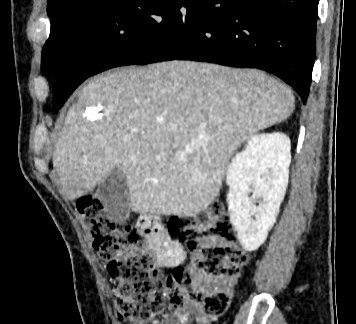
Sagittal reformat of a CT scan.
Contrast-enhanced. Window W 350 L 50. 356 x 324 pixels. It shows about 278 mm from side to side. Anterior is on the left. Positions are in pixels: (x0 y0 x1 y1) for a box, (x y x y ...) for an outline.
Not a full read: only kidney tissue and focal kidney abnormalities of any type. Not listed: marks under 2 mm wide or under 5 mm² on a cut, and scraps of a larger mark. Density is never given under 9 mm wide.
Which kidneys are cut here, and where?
Right kidney tissue: outline (270 132 280 133 291 141 291 162 289 166 288 185 285 190 284 198 279 208 276 219 264 240 255 251 246 252 242 248 235 235 234 226 232 222 232 215 230 213 230 206 228 203 228 190 230 188 228 185 229 166 234 163 234 159 238 157 237 154 242 152 246 148 251 139).
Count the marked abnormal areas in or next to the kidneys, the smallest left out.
None.
No focal abnormality is marked in the right kidney on this image.